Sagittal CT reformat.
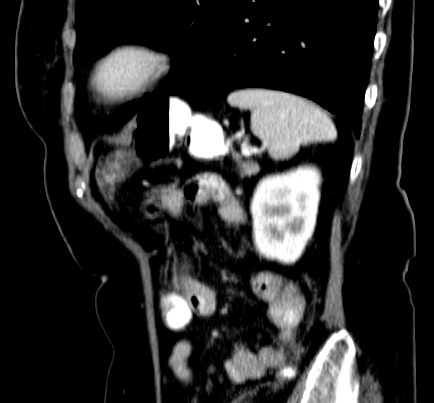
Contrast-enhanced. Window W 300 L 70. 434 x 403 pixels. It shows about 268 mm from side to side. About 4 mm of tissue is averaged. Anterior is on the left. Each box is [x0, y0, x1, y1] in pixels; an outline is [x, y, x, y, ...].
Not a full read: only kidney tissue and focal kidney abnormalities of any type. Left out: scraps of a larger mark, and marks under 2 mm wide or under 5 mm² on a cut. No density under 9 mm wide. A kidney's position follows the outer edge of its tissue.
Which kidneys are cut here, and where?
Left kidney tissue: [249, 165, 323, 266].
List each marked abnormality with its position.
No focal abnormality is marked in the left kidney on this image.